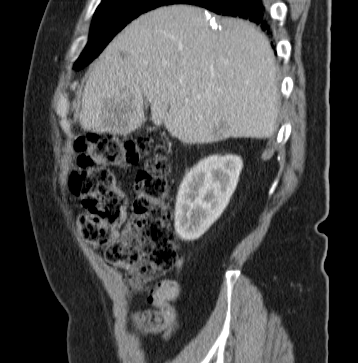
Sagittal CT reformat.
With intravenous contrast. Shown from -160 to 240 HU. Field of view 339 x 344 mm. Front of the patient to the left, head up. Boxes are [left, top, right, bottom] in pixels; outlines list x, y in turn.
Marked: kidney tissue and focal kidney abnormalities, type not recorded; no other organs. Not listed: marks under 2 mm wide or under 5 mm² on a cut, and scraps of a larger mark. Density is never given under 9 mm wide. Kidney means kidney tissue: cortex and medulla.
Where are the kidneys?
Right kidney tissue: outline [226, 154, 238, 156, 242, 160, 241, 171, 234, 191, 222, 214, 214, 221, 205, 233, 197, 239, 186, 241, 179, 237, 175, 230, 175, 205, 178, 190, 188, 171, 197, 163, 206, 157, 212, 155, 223, 156].
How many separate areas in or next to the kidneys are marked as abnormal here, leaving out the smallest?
None to list on this cut.